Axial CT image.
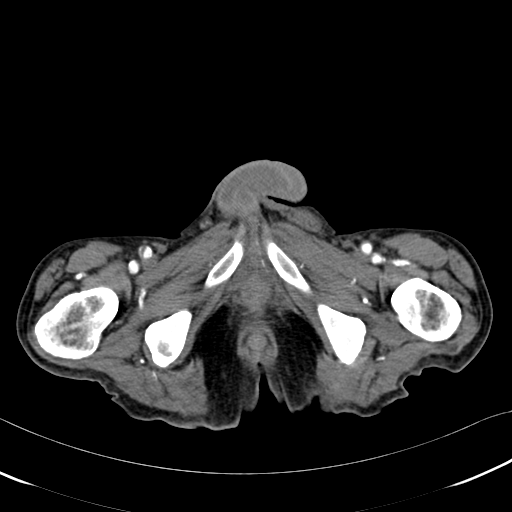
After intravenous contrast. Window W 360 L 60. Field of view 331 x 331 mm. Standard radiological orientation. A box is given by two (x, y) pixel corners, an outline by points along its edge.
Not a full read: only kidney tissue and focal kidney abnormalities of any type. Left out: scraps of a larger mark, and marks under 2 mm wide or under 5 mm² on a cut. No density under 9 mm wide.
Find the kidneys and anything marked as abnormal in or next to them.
The slice lies below the level of the kidneys, by about 23 cm; no kidney tissue is cut.